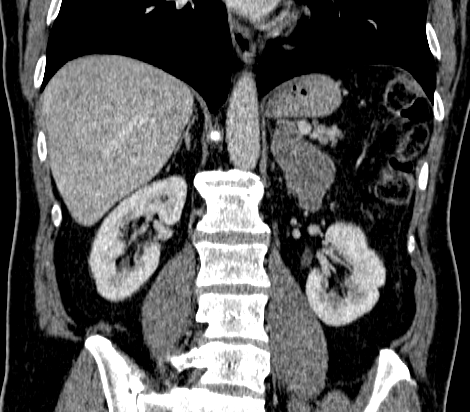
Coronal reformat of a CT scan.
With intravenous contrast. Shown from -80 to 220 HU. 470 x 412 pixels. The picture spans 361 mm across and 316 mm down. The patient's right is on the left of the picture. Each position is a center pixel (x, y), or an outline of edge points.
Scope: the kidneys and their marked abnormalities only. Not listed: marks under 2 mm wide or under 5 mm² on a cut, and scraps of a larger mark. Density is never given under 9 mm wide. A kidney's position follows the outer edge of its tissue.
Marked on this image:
Right kidney tissue: outline (166, 178) (182, 178) (187, 186) (187, 195) (185, 198) (184, 207) (182, 209) (180, 219) (175, 225) (169, 227) (162, 236) (159, 236) (158, 230) (160, 218) (156, 213) (153, 215) (143, 215) (135, 221) (131, 221) (126, 226) (123, 232) (123, 236) (121, 238) (124, 244) (124, 252) (121, 256) (117, 258) (116, 261) (116, 267) (119, 270) (121, 270) (123, 268) (131, 268) (133, 266) (134, 260) (137, 256) (141, 255) (143, 249) (150, 244) (156, 243) (159, 246) (159, 256) (155, 270) (149, 279) (146, 281) (146, 283) (144, 283) (138, 289) (138, 291) (136, 291) (128, 299) (124, 299) (122, 301) (110, 301) (108, 299) (105, 299) (100, 295) (96, 287) (93, 273) (90, 268) (90, 254) (96, 233) (109, 213) (111, 213) (127, 197) (129, 197) (145, 186) (148, 186) (152, 182) (158, 182). Left kidney tissue: outline (335, 223) (354, 225) (361, 229) (365, 235) (367, 245) (371, 251) (374, 252) (382, 260) (384, 266) (384, 283) (378, 291) (378, 301) (366, 315) (363, 315) (347, 326) (328, 326) (323, 322) (310, 305) (308, 295) (306, 293) (306, 284) (308, 282) (310, 272) (314, 268) (322, 268) (322, 286) (328, 293) (336, 295) (342, 299) (349, 290) (349, 271) (343, 261) (337, 259) (337, 254) (335, 250) (336, 250) (332, 248) (332, 246) (329, 244) (327, 240) (325, 240) (328, 227).
No focal lesion is recorded in either kidney on this cut.